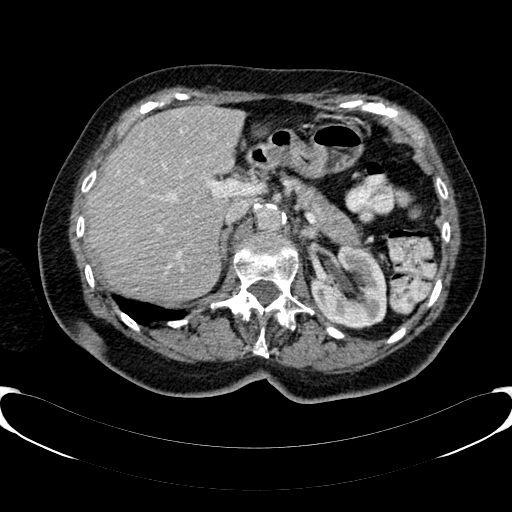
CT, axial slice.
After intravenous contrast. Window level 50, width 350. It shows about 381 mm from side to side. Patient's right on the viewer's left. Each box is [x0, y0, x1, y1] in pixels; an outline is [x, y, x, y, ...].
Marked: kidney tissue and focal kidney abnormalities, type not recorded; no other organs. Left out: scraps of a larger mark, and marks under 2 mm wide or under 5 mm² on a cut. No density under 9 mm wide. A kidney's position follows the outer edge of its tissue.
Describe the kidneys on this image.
No right kidney on this image. Left kidney tissue: outline [343, 248, 359, 249, 365, 252, 376, 263, 384, 275, 384, 279, 387, 285, 387, 312, 382, 320, 375, 323, 372, 326, 357, 329, 345, 327, 333, 322, 322, 311, 313, 296, 312, 284, 314, 279, 331, 286, 343, 297, 345, 297, 349, 302, 364, 304, 367, 301, 367, 296, 362, 290, 362, 284, 360, 279, 353, 272, 346, 269, 339, 261, 340, 251]; the slice crosses its interpolar region.
No abnormality is recorded in the left kidney on this cut.